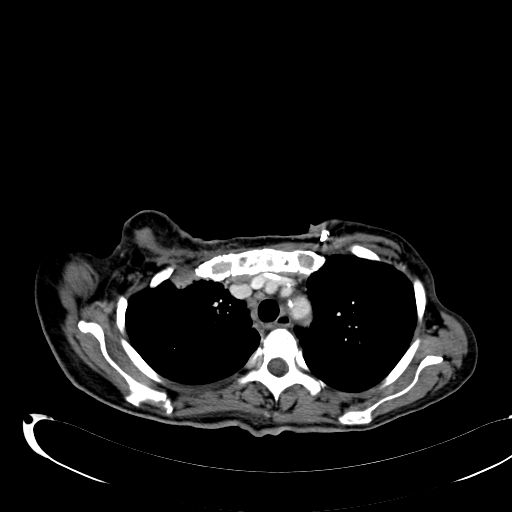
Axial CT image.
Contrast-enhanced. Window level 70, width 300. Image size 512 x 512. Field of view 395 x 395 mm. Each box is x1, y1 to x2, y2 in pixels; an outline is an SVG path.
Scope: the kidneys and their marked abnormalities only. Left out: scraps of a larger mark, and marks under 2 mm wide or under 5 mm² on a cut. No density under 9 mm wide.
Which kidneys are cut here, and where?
The slice lies above the level of the kidneys, by roughly 16 cm; no kidney tissue is cut.
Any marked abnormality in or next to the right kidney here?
No.
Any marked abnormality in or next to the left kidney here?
No.